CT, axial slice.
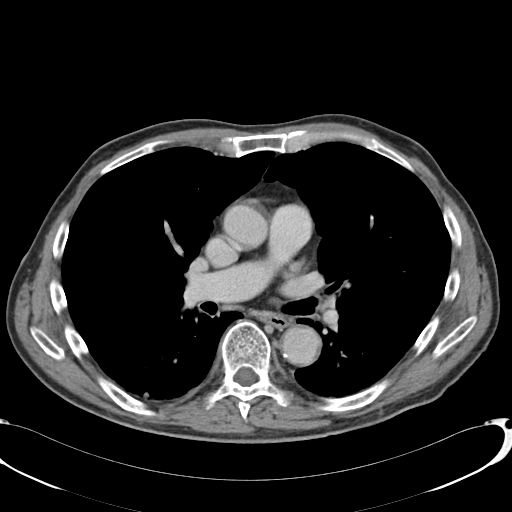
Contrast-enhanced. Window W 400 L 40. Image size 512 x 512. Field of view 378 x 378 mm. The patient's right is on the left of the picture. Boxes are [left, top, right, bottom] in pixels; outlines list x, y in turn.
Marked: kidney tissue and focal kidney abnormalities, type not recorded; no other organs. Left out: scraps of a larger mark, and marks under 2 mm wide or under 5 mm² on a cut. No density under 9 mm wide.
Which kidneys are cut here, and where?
This slice is roughly 16 cm above the level of the kidneys and shows no kidney.
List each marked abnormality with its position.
None.